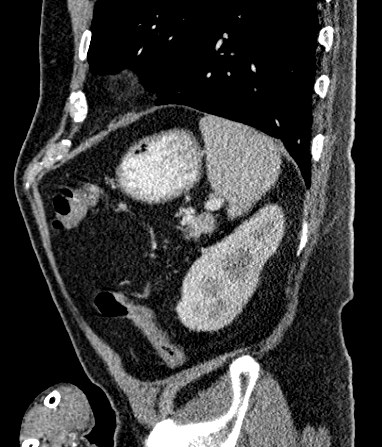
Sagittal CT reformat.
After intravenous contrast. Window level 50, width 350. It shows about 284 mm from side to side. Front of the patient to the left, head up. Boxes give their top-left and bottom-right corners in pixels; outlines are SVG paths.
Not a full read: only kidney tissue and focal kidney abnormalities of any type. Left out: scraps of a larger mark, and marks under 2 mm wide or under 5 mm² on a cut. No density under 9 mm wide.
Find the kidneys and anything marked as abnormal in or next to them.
Left kidney tissue: x1=173 y1=204 x2=286 y2=335.
No lesion is recorded in the left kidney on this cut.